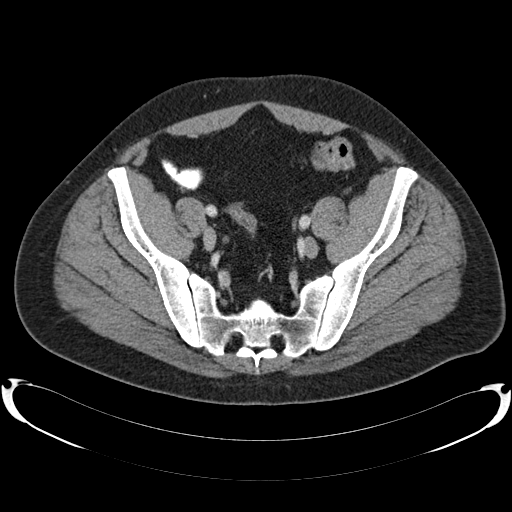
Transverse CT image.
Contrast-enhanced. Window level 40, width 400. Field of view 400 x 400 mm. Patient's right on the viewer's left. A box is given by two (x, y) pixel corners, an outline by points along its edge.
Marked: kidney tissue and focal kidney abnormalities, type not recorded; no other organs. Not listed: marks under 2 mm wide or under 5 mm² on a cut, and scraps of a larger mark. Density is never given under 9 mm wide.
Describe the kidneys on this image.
This slice is roughly 12 cm below the level of the kidneys and shows no kidney.